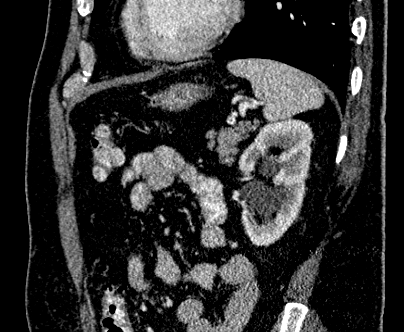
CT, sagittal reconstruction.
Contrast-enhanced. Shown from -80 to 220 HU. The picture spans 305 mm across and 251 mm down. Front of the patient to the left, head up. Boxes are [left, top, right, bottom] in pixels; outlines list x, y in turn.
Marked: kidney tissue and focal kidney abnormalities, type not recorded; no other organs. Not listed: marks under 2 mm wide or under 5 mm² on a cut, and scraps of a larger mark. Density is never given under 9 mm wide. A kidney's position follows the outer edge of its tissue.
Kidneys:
Left kidney [237, 117, 315, 247].
The left kidney shows no marked abnormality here.